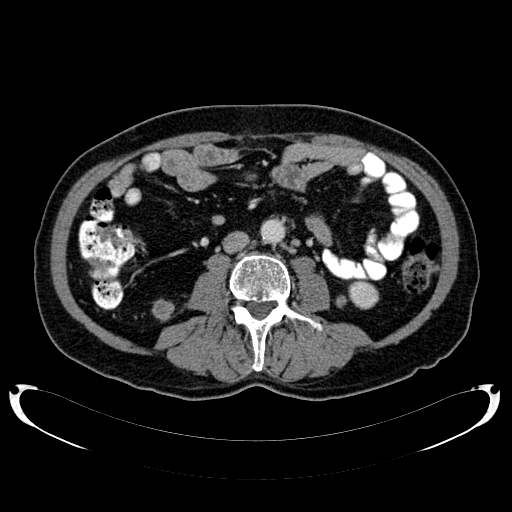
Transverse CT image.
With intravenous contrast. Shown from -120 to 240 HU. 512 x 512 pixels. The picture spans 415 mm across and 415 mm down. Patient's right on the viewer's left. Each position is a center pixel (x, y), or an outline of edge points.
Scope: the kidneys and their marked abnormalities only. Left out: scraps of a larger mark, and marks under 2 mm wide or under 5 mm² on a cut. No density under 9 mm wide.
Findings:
The right kidney ends at about this level. Left kidney tissue: outline (355, 281) (363, 281) (364, 283) (369, 283) (373, 285) (378, 290) (379, 301) (373, 307) (360, 308) (350, 300) (349, 285) (354, 283); the slice crosses its lower pole.
The left kidney shows no marked focal abnormality here.